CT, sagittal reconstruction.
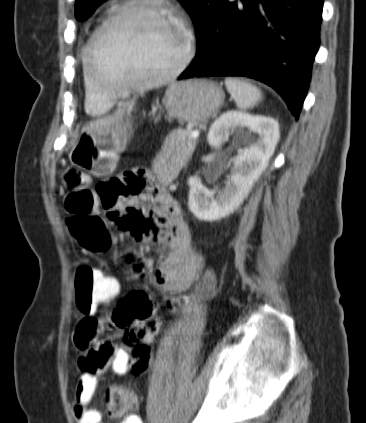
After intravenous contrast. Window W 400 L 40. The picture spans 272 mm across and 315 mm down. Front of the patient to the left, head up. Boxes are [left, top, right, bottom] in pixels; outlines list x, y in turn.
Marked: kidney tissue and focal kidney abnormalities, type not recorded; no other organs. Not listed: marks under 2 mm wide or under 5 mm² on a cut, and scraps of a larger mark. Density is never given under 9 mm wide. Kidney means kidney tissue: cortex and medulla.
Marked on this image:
The left renal parenchyma is at [186, 109, 280, 222].